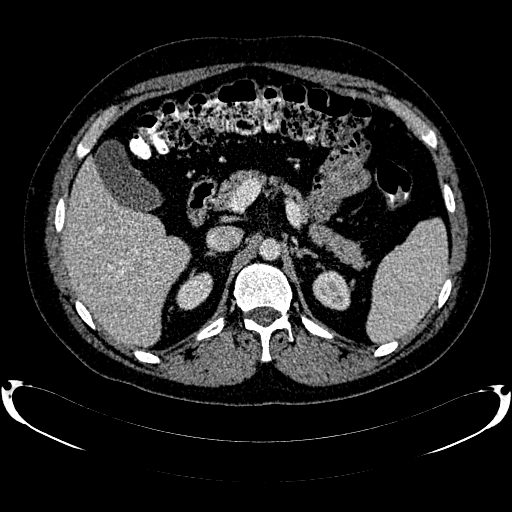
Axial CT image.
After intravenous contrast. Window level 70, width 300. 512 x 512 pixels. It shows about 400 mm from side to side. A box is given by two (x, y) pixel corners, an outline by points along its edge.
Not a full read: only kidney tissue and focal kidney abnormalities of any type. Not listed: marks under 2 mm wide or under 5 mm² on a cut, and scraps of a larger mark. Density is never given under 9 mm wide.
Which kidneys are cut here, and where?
Right kidney (173, 271)-(214, 310), cut through its upper third. The left renal parenchyma is at (310, 269)-(353, 312); the slice crosses its upper third.
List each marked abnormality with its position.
No focal abnormality is marked in either kidney on this image.